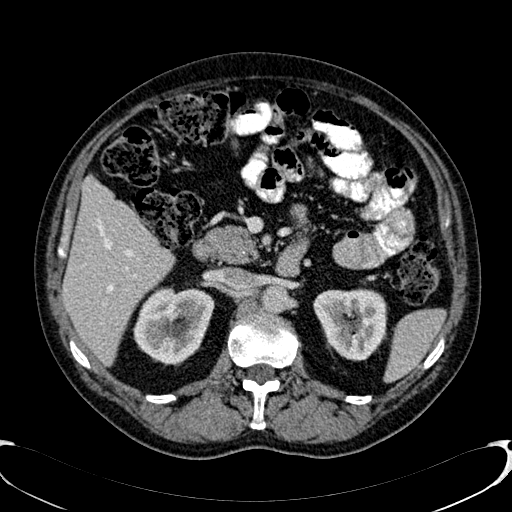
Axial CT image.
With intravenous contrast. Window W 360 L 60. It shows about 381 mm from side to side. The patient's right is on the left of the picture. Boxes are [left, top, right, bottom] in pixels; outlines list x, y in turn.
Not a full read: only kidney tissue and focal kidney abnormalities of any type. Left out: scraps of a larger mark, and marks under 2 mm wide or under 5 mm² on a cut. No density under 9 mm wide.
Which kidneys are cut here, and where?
Right kidney tissue: [132, 286, 216, 366]. Left kidney [312, 287, 388, 363].
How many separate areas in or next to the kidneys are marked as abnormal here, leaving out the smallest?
None.
No focal abnormality is marked in either kidney on this image.